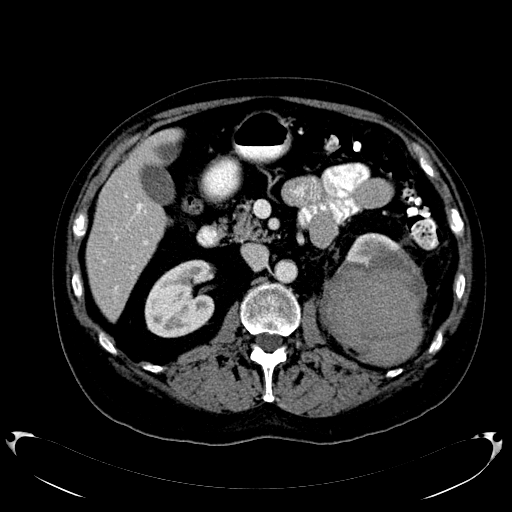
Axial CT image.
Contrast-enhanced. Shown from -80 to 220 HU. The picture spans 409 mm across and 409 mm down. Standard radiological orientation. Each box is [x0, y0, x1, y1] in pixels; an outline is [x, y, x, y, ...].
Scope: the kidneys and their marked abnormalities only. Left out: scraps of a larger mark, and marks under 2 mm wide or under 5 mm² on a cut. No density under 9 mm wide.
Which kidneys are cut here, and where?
Right kidney tissue: outline [192, 260, 202, 260, 203, 262, 208, 263, 214, 270, 213, 278, 206, 279, 200, 283, 196, 283, 192, 288, 192, 297, 194, 299, 198, 297, 199, 295, 208, 295, 213, 299, 214, 310, 212, 317, 208, 320, 207, 323, 204, 324, 202, 327, 196, 329, 194, 332, 181, 335, 180, 337, 162, 338, 159, 335, 151, 332, 148, 328, 145, 319, 146, 300, 148, 299, 151, 289, 153, 288, 155, 283, 164, 274, 177, 267, 178, 265, 191, 262]; the slice crosses its middle third. Left kidney tissue: outline [364, 234, 383, 235, 399, 244, 404, 251, 381, 250, 370, 259, 372, 264, 369, 267, 358, 262, 346, 260, 349, 250, 357, 238, 360, 235].
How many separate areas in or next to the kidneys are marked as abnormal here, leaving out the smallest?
One.
The left kidney has a focal lesion of 9.5 x 8.6 cm, outline [380, 250, 402, 250, 406, 252, 406, 254, 415, 263, 416, 268, 424, 277, 426, 285, 426, 298, 425, 296, 424, 302, 422, 299, 421, 301, 421, 326, 423, 331, 423, 340, 422, 339, 421, 342, 419, 342, 416, 352, 411, 359, 391, 367, 376, 367, 372, 364, 364, 363, 365, 362, 362, 361, 358, 355, 360, 354, 359, 352, 353, 348, 347, 348, 343, 345, 340, 345, 337, 342, 333, 334, 330, 331, 328, 332, 328, 329, 321, 318, 321, 302, 323, 298, 325, 283, 338, 271, 346, 260, 359, 262, 368, 267, 372, 263, 370, 258]; about 60 HU inside, lower than the kidney tissue beside it (about 100 HU).
No focal lesion is recorded in the right kidney on this cut.